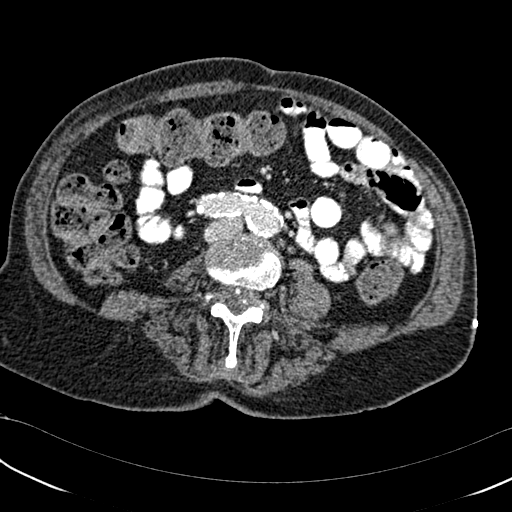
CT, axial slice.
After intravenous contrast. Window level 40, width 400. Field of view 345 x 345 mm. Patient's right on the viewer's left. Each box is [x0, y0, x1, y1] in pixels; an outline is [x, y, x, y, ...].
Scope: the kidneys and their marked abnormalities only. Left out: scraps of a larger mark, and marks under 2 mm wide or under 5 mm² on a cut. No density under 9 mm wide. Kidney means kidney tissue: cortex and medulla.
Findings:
The slice lies below the level of the kidney, by less than 3 cm; no kidney tissue is cut.